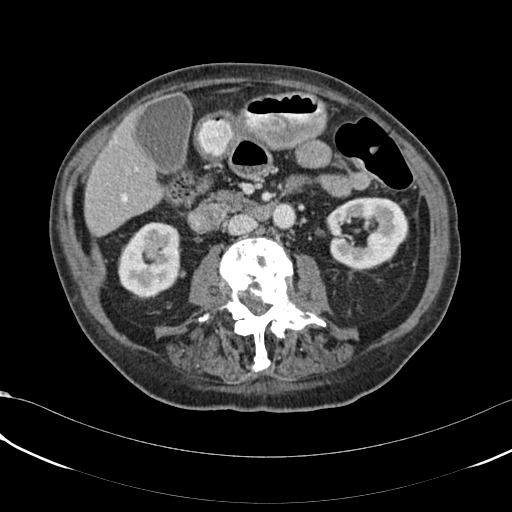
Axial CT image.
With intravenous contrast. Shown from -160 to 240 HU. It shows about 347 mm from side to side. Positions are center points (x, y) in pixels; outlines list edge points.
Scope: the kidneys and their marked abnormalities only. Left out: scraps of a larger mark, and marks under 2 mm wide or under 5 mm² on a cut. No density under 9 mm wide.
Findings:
Right kidney tissue: outline (151, 223) (167, 224) (168, 226) (171, 226) (177, 230) (177, 234) (179, 235) (179, 277) (177, 278) (176, 282) (173, 284) (171, 288) (160, 292) (155, 297) (139, 297) (138, 295) (128, 291) (122, 285) (120, 276) (120, 260) (122, 251) (124, 250) (128, 242) (134, 237) (134, 235) (140, 229) (142, 229) (145, 225); the slice crosses its lower third. Left kidney tissue: outline (363, 198) (388, 199) (389, 201) (397, 204) (403, 211) (404, 216) (406, 217) (407, 235) (406, 239) (398, 246) (397, 251) (390, 260) (380, 264) (379, 266) (373, 267) (372, 269) (356, 270) (351, 269) (349, 266) (341, 263) (333, 257) (331, 252) (331, 242) (333, 236) (329, 232) (328, 222) (326, 221) (326, 218) (331, 214) (331, 212) (334, 211) (336, 208) (340, 207) (341, 205) (346, 204) (347, 202) (352, 201) (353, 199).
No focal abnormality is marked in either kidney on this image.